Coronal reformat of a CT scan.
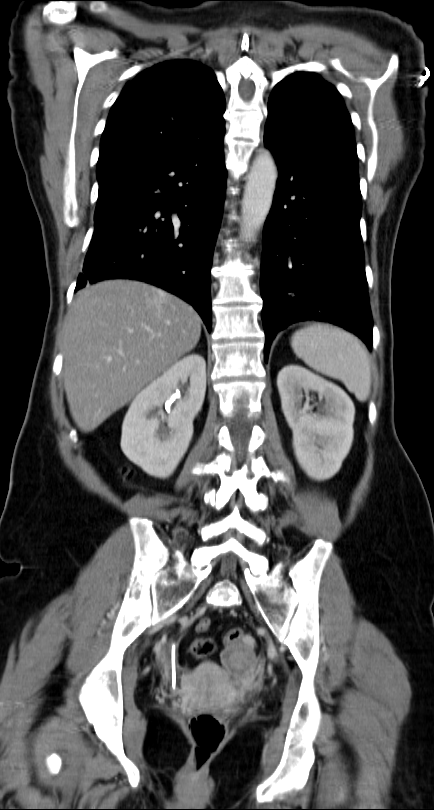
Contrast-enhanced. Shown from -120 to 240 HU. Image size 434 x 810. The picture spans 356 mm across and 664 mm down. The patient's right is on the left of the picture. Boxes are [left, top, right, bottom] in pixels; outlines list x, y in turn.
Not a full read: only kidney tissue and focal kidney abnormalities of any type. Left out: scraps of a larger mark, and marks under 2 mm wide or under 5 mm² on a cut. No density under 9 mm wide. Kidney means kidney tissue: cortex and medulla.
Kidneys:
Right kidney tissue: outline [190, 355, 199, 355, 205, 361, 205, 396, 200, 409, 193, 419, 193, 432, 187, 449, 174, 471, 167, 478, 159, 478, 150, 475, 130, 459, 128, 459, 121, 448, 122, 425, 129, 407, 139, 394, 170, 367]. Left kidney tissue: outline [290, 364, 295, 364, 297, 366, 306, 368, 328, 382, 331, 382, 338, 386, 350, 397, 353, 405, 355, 406, 355, 419, 353, 422, 353, 440, 351, 448, 342, 463, 339, 471, 334, 476, 326, 480, 316, 480, 307, 475, 307, 473, 297, 461, 293, 445, 293, 433, 286, 421, 282, 410, 277, 384, 279, 372].
No focal abnormality is recorded in either kidney on this cut.